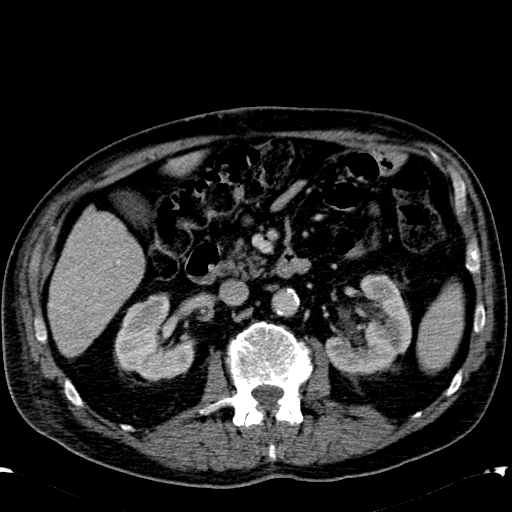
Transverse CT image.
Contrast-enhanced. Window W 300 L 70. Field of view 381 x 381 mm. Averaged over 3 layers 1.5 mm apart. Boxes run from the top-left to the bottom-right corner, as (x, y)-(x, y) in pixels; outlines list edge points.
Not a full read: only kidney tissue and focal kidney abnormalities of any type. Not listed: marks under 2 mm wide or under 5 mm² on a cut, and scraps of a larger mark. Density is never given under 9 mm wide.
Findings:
The right renal parenchyma is at (114, 291)-(197, 383); the slice crosses its mid portion. The left renal parenchyma is at (324, 272)-(414, 376), at the level of its mid portion.